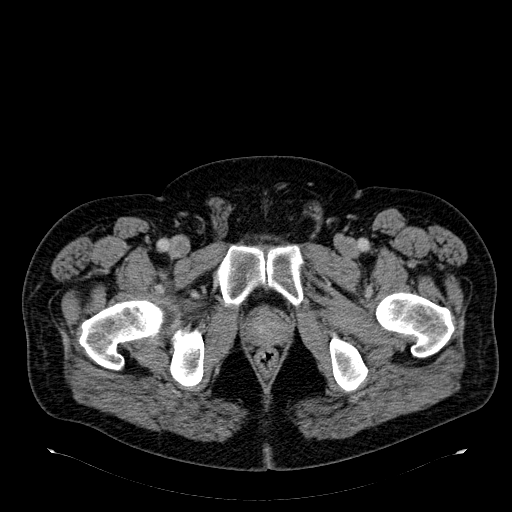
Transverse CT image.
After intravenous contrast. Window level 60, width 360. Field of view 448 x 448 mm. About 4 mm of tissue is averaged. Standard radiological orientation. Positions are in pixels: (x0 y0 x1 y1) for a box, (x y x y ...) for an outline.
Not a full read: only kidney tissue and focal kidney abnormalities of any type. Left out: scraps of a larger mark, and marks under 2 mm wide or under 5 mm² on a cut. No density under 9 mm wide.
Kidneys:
The slice lies below the level of the kidneys, by roughly 24 cm; no kidney tissue is cut.